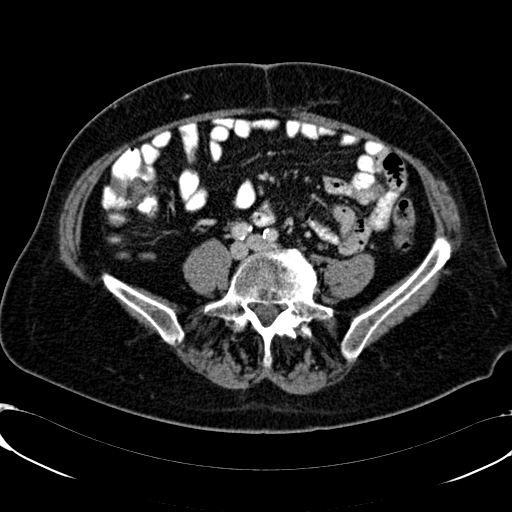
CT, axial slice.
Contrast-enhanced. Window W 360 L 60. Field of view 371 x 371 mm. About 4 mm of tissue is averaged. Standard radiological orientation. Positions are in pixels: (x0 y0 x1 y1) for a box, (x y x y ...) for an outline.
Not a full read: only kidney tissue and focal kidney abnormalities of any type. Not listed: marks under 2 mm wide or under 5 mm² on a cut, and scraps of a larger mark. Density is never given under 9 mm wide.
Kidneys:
This slice is about 3 cm below the level of the kidneys and shows no kidney.